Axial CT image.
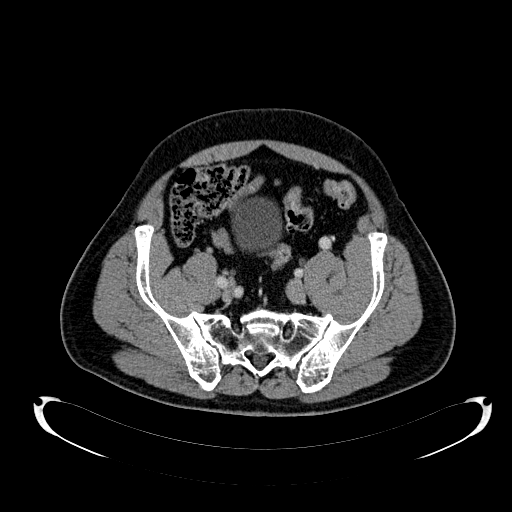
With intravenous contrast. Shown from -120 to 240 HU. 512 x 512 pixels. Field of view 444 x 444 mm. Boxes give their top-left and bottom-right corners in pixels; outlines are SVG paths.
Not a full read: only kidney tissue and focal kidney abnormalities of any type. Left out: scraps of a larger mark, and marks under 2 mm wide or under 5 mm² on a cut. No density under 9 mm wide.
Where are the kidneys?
The slice lies below the level of the kidneys, by roughly 8 cm; no kidney tissue is cut.
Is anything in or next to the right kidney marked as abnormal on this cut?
No.
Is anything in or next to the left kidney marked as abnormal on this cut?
No.